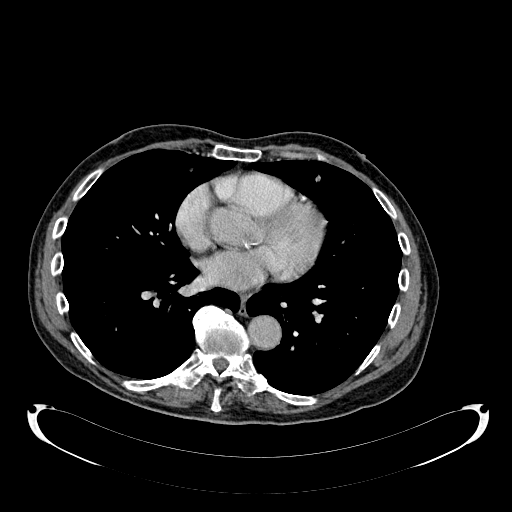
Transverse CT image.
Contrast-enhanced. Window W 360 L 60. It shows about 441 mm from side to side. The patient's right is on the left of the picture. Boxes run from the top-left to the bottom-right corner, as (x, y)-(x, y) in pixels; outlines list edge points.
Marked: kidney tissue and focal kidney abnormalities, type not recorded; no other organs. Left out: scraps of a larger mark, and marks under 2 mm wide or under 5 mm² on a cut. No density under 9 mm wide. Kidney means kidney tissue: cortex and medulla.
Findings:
This slice is roughly 9 cm above the level of the kidneys and shows no kidney.